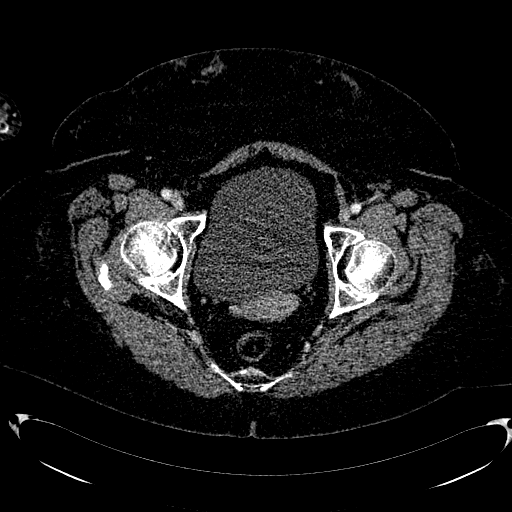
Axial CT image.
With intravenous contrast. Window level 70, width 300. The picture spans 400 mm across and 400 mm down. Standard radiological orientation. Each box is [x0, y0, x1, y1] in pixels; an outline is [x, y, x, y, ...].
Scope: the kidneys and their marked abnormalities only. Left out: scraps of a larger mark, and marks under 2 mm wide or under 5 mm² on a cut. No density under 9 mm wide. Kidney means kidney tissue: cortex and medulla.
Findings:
The slice lies below the level of the kidneys, by roughly 12 cm; no kidney tissue is cut.